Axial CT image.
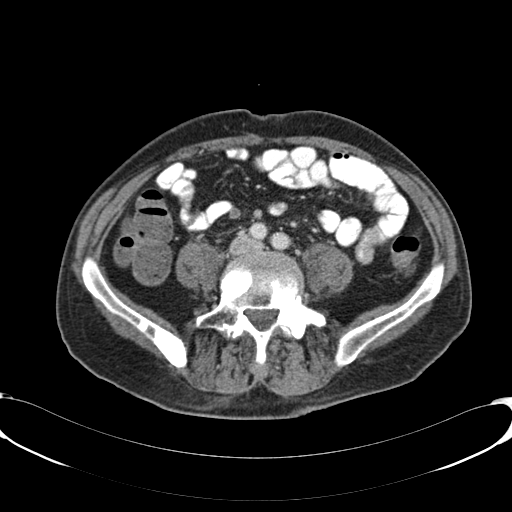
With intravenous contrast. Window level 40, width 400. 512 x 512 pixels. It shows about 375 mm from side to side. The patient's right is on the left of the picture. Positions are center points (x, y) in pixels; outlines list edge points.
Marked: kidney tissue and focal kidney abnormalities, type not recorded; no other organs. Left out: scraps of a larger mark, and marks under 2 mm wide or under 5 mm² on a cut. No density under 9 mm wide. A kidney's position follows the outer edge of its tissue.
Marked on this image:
No kidney is on this slice, which lies about 4 cm below the level of the kidneys.